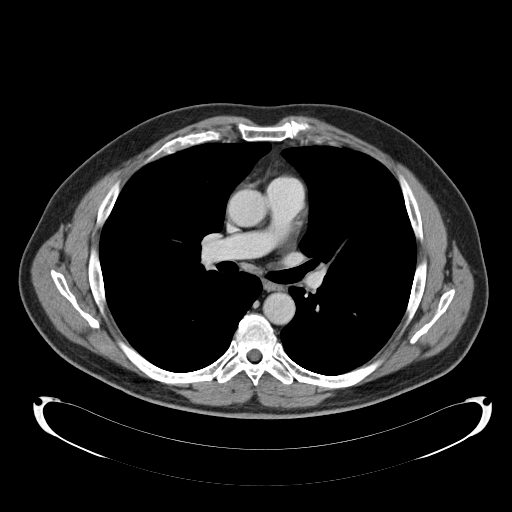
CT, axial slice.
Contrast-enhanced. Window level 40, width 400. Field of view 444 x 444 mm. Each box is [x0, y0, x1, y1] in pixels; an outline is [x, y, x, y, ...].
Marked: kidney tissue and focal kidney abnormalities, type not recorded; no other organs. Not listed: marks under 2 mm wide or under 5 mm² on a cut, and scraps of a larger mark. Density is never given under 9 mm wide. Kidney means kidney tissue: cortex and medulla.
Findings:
This slice is roughly 17 cm above the level of the kidneys and shows no kidney.